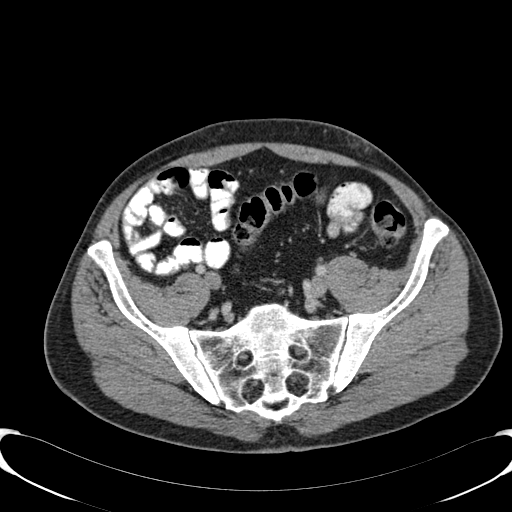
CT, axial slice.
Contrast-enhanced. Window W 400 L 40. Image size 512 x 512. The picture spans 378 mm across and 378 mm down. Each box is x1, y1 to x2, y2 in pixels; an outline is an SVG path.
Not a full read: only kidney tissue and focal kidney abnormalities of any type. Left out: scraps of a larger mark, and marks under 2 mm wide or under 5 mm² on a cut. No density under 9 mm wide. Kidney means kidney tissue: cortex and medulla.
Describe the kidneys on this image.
No kidney is on this slice, which lies roughly 7 cm below the level of the kidney.